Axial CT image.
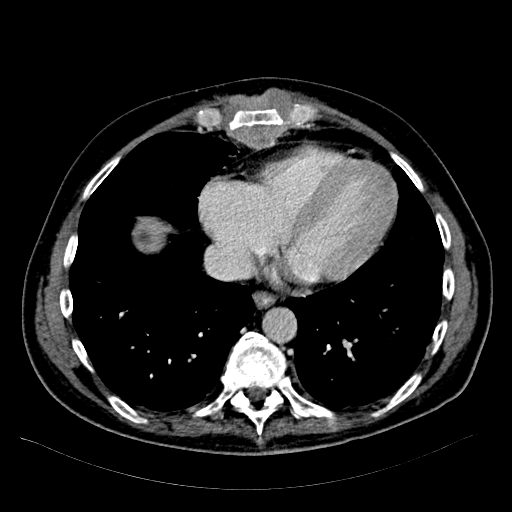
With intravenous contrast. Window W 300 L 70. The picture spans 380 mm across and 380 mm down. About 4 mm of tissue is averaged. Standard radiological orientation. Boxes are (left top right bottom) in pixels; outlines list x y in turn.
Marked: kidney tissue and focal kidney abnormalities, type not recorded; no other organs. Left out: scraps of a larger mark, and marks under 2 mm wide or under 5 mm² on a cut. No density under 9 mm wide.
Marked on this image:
The slice lies above the level of the kidneys, by about 8 cm; no kidney tissue is cut.